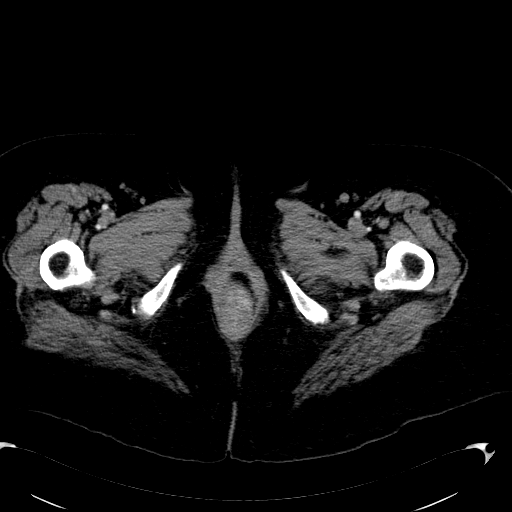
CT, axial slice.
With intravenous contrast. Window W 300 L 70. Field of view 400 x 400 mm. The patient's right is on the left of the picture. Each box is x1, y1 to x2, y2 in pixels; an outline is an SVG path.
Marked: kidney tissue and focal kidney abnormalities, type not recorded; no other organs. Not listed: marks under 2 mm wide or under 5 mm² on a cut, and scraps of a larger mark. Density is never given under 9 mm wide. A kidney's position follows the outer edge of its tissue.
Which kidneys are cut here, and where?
No kidney is on this slice, which lies about 24 cm below the level of the kidneys.
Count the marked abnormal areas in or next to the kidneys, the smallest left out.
None.